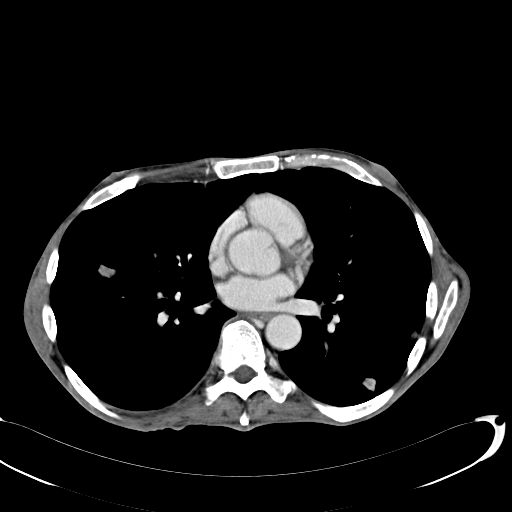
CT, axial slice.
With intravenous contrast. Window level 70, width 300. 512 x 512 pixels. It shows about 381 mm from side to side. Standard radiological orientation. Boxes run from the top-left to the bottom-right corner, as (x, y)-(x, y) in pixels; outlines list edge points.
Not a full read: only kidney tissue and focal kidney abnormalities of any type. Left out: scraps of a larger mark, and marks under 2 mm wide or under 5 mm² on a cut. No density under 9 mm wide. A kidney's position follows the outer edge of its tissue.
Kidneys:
This slice is about 17 cm above the level of the kidney and shows no kidney.